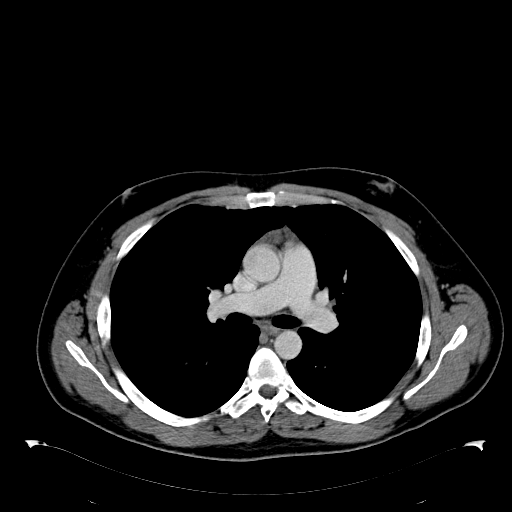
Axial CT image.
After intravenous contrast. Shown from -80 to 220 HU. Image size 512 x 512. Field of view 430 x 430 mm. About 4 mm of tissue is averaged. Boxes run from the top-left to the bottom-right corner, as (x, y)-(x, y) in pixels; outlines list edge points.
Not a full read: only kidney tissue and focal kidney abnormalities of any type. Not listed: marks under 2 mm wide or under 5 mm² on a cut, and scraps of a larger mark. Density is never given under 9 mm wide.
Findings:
The slice lies above the level of the kidneys, by about 16 cm; no kidney tissue is cut.